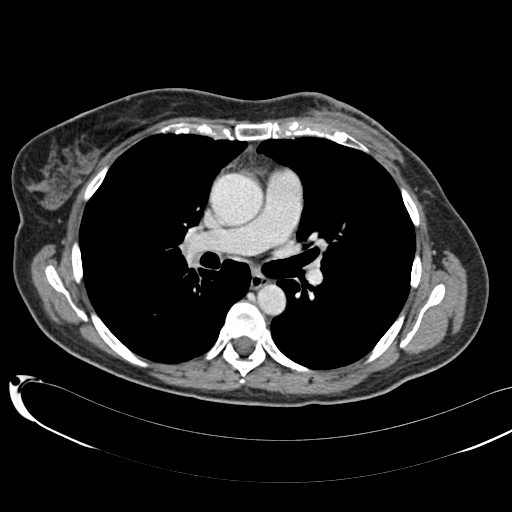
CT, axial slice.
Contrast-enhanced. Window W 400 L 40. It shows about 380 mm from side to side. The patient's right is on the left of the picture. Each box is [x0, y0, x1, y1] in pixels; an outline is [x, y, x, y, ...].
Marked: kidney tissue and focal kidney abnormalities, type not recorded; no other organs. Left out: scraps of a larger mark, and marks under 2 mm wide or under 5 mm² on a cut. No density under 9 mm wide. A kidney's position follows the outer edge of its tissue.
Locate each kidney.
The slice lies above the level of the kidneys, by about 14 cm; no kidney tissue is cut.
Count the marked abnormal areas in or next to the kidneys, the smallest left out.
None.